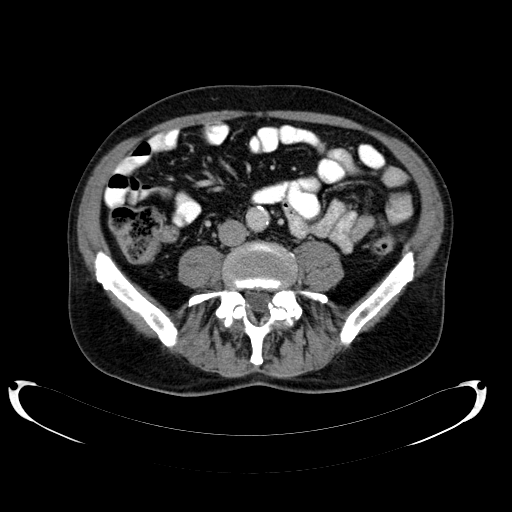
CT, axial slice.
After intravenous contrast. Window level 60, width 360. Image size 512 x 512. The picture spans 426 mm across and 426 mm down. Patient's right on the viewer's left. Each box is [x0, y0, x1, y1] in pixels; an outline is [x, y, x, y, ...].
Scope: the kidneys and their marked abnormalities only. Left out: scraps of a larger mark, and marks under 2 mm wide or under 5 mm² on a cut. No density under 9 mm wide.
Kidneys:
The slice lies below the level of the kidneys, by less than 3 cm; no kidney tissue is cut.